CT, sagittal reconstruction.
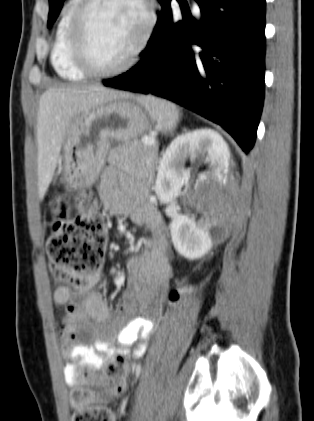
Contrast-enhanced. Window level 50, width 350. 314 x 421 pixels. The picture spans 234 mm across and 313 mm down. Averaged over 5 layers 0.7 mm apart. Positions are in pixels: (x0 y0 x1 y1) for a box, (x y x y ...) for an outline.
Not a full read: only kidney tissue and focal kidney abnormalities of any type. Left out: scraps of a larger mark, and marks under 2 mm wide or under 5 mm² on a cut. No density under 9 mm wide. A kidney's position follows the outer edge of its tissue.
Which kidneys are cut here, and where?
Left kidney tissue: in two parts, outline (203 128 212 129 218 133 229 145 231 157 230 167 223 168 221 172 224 181 219 182 213 175 210 175 207 177 207 179 199 182 195 186 191 184 184 188 177 198 177 205 169 205 162 201 156 195 155 191 152 189 155 184 155 180 159 171 163 154 169 148 173 140 180 135 185 135 188 132 192 132) and outline (202 212 209 212 208 216 210 218 207 221 212 225 209 232 209 235 213 242 213 247 205 257 196 260 188 260 182 257 175 249 172 238 171 224 173 218 186 218 188 220 191 220 200 217 202 215).
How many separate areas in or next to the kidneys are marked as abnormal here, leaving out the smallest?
One.
- 63 mm focal lesion of the left kidney, posterior part, outline (230 161 237 168 238 173 235 175 240 179 240 191 237 193 240 197 235 201 238 211 234 218 236 220 234 226 235 229 231 231 231 235 224 242 215 245 213 244 209 236 209 231 212 226 206 220 210 219 208 218 209 214 207 212 201 212 195 209 192 204 182 203 179 196 194 188 199 181 206 179 209 175 214 175 218 181 222 182 224 180 221 174 222 168 231 167 232 165); mean about 55 HU, lower than the kidney tissue beside it (about 120 HU).